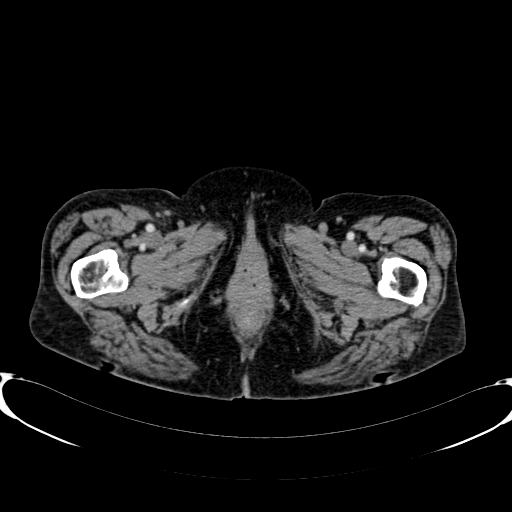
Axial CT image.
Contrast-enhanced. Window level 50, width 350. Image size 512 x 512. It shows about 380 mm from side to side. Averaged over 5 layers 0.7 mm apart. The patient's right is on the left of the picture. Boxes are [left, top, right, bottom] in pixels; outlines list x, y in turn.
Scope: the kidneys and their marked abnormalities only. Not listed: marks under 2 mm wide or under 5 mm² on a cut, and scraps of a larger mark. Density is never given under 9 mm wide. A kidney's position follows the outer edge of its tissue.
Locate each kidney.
The slice lies below the level of the kidney, by about 19 cm; no kidney tissue is cut.
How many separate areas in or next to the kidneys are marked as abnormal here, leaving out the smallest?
None.